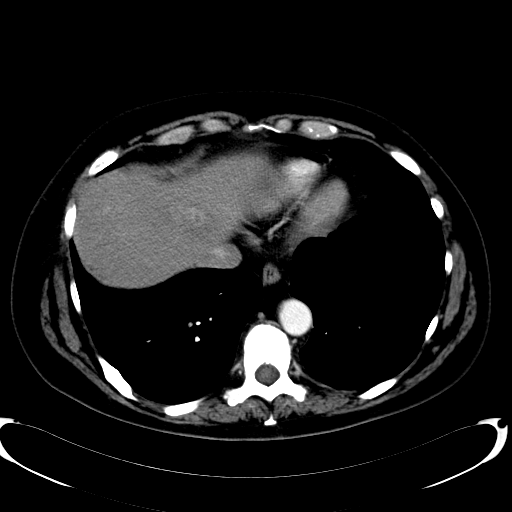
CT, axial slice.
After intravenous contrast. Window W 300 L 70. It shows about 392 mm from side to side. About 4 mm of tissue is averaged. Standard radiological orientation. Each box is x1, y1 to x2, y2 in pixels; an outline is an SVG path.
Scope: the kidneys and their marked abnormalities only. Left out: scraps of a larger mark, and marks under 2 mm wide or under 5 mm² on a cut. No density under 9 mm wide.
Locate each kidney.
The slice lies above the level of the kidneys, by roughly 8 cm; no kidney tissue is cut.
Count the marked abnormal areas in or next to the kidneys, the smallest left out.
None.